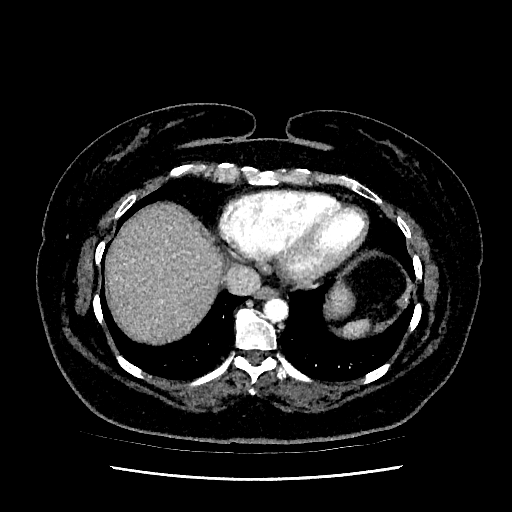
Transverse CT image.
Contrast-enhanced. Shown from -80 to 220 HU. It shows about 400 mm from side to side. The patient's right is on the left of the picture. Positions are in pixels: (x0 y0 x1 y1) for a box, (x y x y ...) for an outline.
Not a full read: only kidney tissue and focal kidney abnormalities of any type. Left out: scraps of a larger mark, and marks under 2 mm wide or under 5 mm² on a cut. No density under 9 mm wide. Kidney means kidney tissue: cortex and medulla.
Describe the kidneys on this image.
The slice lies above the level of the kidneys, by roughly 6 cm; no kidney tissue is cut.